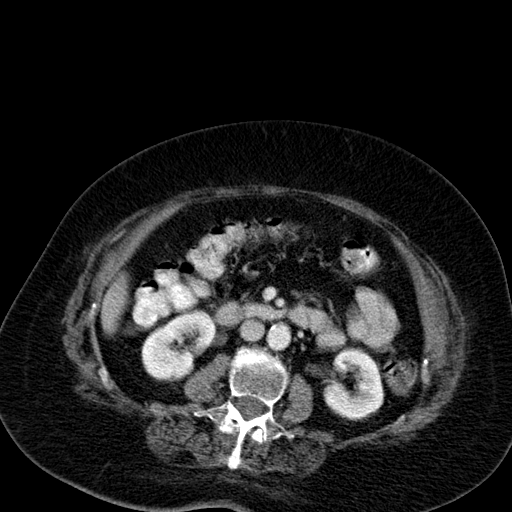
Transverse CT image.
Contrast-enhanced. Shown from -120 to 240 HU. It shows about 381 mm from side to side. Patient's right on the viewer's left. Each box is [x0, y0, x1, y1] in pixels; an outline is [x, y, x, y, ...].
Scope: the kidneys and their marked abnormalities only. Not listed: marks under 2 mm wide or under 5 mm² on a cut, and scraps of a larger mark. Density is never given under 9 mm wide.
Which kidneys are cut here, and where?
Right kidney tissue: [140, 310, 217, 381]. Left kidney [323, 347, 386, 421], cut through its middle third.
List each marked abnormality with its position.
No focal abnormality is recorded in either kidney on this cut.